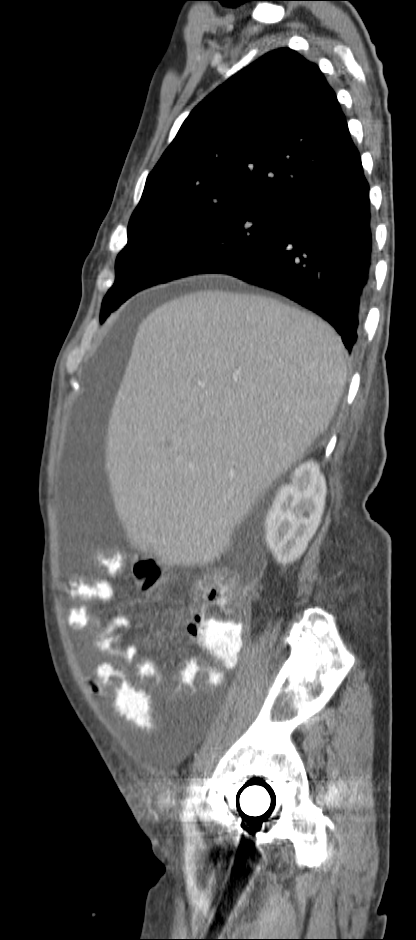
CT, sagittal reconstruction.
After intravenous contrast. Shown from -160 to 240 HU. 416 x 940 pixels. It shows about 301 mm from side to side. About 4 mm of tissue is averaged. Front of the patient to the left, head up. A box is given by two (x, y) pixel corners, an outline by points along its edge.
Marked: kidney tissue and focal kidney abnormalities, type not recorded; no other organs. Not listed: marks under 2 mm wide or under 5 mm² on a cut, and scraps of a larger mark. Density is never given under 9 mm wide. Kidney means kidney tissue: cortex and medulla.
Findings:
Right kidney tissue: outline (307, 461) (316, 461) (318, 463) (320, 471) (325, 479) (327, 486) (327, 498) (324, 507) (324, 512) (317, 531) (312, 537) (302, 555) (288, 565) (281, 565) (276, 560) (266, 542) (267, 512) (272, 506) (277, 491) (280, 487) (289, 481) (292, 472) (298, 465).
The right kidney shows no marked focal abnormality here.